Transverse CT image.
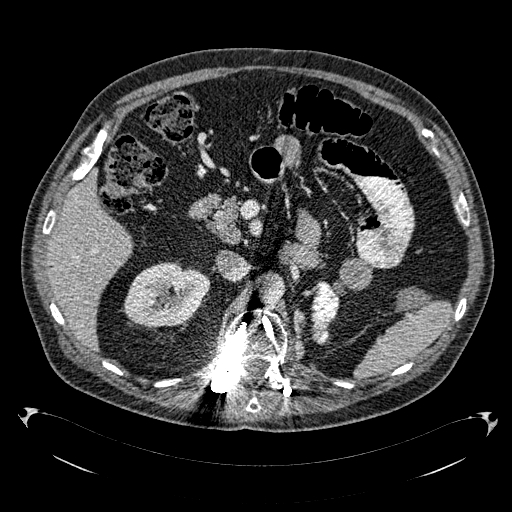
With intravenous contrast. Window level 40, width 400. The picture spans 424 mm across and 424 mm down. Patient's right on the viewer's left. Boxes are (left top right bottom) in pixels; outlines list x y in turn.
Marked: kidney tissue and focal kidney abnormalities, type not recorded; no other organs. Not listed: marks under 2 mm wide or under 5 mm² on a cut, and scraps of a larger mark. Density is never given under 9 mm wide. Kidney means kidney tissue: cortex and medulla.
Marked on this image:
The right renal parenchyma is at (124 262 212 328), cut through its upper pole. The left kidney is absent.
No lesion is recorded in the right kidney on this cut.